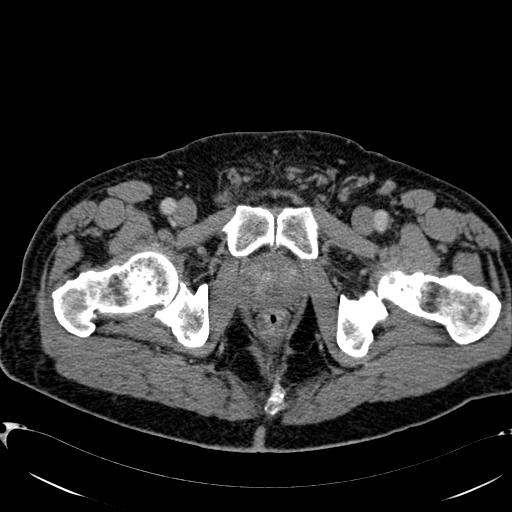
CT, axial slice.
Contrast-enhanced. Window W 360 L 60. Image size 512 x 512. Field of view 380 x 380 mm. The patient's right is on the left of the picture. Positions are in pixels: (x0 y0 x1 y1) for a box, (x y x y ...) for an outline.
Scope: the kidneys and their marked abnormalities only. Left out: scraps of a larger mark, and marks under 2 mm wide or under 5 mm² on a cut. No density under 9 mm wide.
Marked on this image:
No kidney is on this slice, which lies roughly 21 cm below the level of the kidney.